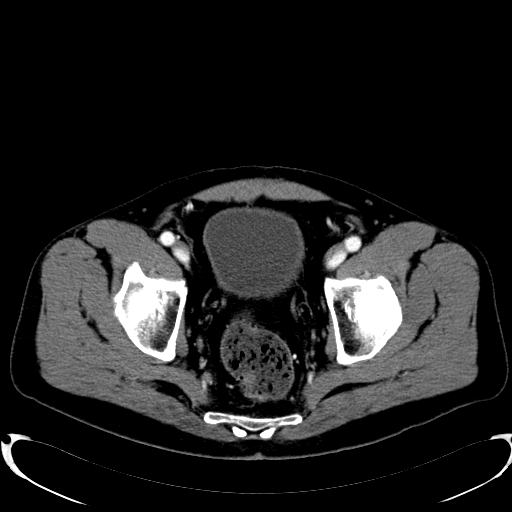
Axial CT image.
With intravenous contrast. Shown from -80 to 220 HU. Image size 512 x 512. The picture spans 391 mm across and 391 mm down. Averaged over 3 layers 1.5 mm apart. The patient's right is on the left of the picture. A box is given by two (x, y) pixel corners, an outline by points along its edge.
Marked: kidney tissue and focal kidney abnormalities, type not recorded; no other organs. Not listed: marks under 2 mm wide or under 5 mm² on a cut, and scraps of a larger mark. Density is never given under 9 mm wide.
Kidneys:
This slice is about 13 cm below the level of the kidney and shows no kidney.